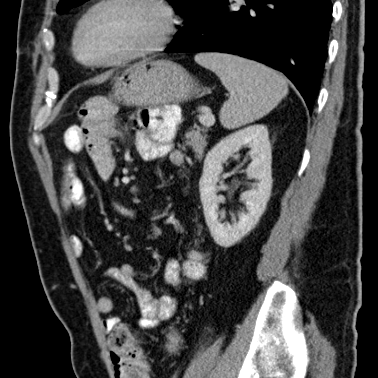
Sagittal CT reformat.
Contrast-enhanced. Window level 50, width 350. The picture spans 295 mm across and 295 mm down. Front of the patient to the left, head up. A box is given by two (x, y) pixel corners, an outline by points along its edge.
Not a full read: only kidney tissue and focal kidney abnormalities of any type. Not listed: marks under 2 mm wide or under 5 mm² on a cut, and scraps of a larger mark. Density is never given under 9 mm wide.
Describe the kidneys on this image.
Left kidney (197, 123)-(274, 249).
No focal abnormality is marked in the left kidney on this image.